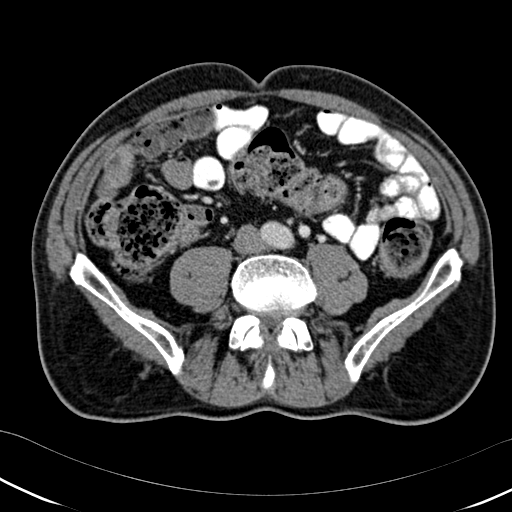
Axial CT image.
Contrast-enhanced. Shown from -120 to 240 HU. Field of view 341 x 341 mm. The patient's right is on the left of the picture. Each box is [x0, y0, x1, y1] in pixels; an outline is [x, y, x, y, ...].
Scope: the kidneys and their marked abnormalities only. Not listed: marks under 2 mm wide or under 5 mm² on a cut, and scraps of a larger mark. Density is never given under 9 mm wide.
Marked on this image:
No kidney is on this slice, which lies about 4 cm below the level of the kidneys.